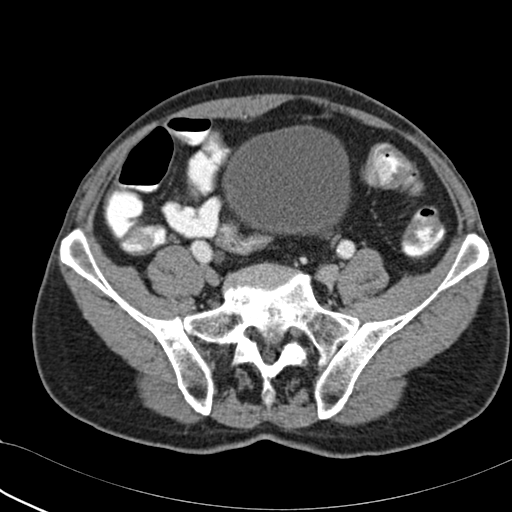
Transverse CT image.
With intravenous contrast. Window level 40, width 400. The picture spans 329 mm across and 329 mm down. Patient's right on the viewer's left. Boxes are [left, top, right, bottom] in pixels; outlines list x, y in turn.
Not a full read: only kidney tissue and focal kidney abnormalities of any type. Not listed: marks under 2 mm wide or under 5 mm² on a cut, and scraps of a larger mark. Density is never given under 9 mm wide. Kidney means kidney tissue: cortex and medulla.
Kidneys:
No kidney is on this slice, which lies roughly 8 cm below the level of the kidney.